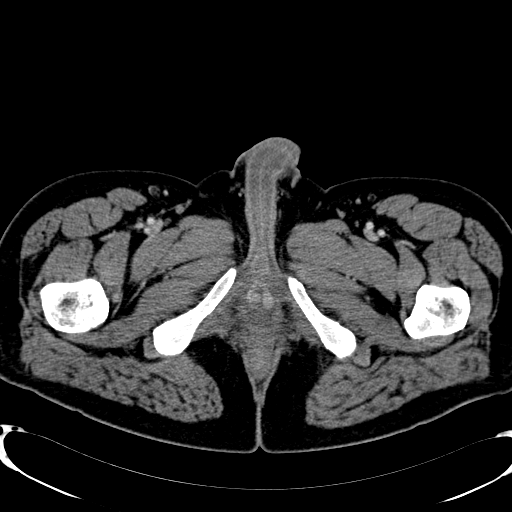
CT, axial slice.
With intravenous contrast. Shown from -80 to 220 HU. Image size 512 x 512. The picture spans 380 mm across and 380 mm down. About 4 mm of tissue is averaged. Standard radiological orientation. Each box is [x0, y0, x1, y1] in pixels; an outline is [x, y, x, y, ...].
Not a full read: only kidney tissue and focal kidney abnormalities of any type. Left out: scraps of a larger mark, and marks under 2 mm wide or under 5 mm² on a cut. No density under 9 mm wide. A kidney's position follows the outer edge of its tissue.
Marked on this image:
The slice lies below the level of the kidneys, by about 27 cm; no kidney tissue is cut.